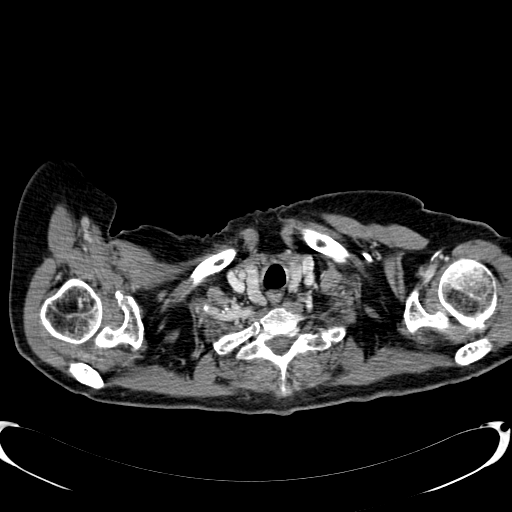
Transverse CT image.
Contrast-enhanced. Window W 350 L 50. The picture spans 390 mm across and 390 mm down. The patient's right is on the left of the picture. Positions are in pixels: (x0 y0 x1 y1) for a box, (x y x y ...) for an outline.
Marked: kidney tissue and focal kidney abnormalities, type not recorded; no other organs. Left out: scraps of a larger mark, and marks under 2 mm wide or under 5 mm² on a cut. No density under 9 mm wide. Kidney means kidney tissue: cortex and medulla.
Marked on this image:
No kidney is on this slice, which lies roughly 27 cm above the level of the kidney.